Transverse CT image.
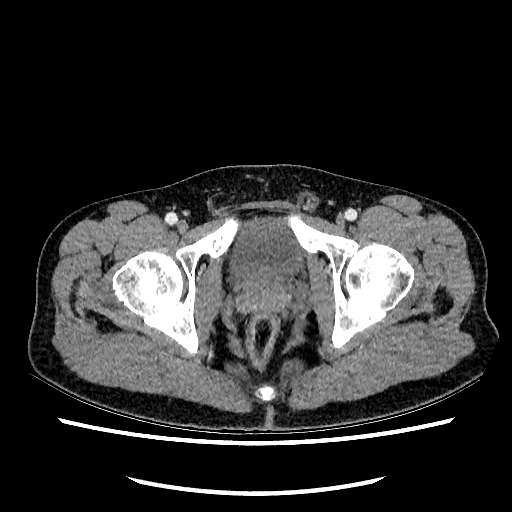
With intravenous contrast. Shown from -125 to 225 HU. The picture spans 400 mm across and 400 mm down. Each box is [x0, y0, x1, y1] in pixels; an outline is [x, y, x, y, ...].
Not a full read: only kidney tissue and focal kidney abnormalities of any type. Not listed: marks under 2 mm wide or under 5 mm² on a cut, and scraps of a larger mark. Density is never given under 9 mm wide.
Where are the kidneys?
This slice is roughly 19 cm below the level of the kidneys and shows no kidney.
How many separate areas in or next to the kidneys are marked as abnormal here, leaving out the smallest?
None.